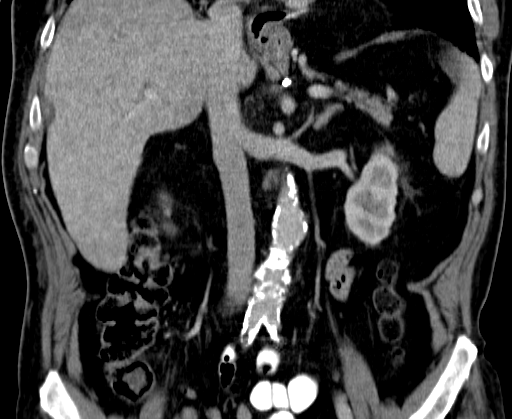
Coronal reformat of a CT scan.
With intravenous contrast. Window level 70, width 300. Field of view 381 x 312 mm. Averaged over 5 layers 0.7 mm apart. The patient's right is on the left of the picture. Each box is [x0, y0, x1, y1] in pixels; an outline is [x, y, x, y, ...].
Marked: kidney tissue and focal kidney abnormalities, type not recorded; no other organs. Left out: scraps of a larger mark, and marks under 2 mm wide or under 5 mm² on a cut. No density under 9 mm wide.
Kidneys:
No right kidney on this image. Left kidney tissue: [342, 147, 399, 246].